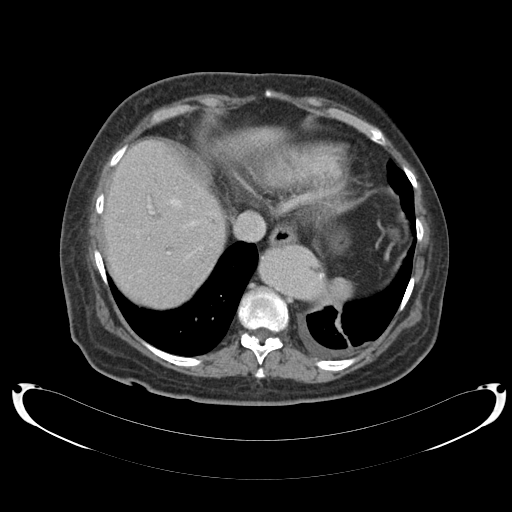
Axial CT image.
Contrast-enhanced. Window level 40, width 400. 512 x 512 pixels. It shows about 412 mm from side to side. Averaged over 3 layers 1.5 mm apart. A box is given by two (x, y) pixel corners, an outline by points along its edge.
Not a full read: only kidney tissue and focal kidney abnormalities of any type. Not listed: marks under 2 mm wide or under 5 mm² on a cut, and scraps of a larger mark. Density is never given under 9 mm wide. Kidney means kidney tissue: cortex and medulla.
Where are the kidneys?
This slice is about 5 cm above the level of the kidneys and shows no kidney.
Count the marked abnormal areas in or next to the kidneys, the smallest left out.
None.